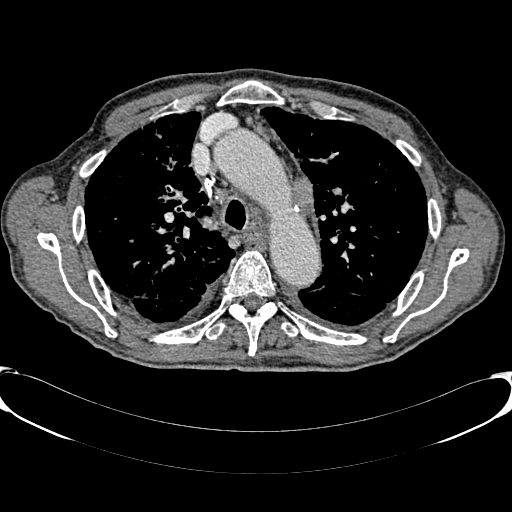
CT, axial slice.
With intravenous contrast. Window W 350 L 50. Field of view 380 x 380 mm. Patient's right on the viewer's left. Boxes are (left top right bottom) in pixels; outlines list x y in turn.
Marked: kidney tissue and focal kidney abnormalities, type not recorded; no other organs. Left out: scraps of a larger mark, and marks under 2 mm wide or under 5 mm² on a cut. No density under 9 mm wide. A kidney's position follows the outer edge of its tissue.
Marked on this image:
This slice is roughly 18 cm above the level of the kidneys and shows no kidney.